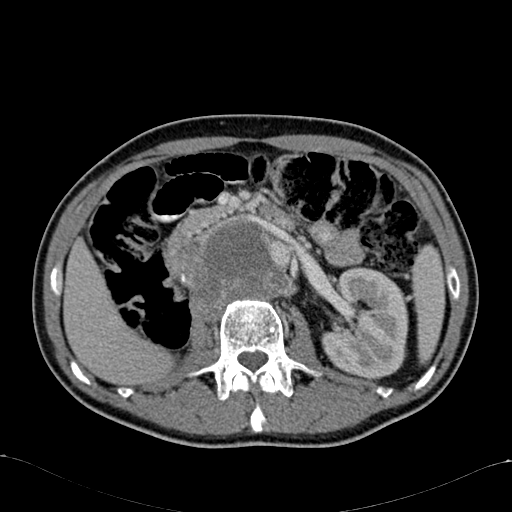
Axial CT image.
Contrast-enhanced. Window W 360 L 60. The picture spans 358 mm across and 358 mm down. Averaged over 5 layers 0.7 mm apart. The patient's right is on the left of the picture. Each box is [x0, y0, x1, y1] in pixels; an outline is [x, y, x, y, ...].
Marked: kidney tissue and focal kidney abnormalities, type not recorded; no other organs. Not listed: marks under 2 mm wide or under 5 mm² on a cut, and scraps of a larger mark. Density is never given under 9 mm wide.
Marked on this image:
The right renal fossa holds no kidney. Left kidney [320, 265, 410, 381], at the level of its middle third.
No focal abnormality is marked in the left kidney on this image.